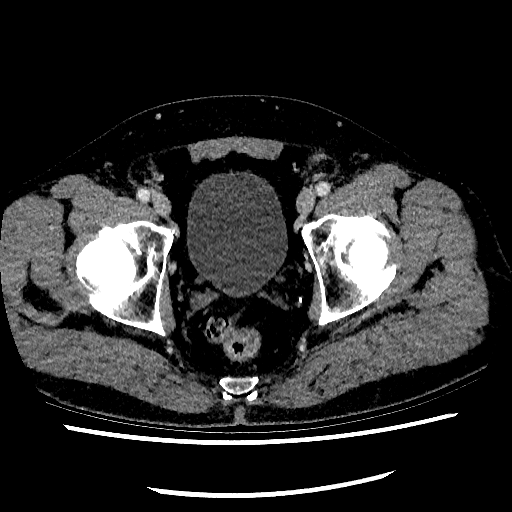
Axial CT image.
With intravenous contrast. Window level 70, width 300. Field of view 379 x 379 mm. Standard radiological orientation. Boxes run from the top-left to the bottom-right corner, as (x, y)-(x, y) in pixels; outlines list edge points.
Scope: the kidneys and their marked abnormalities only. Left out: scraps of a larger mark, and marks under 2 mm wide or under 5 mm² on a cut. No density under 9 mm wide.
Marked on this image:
The slice lies below the level of the kidneys, by about 17 cm; no kidney tissue is cut.